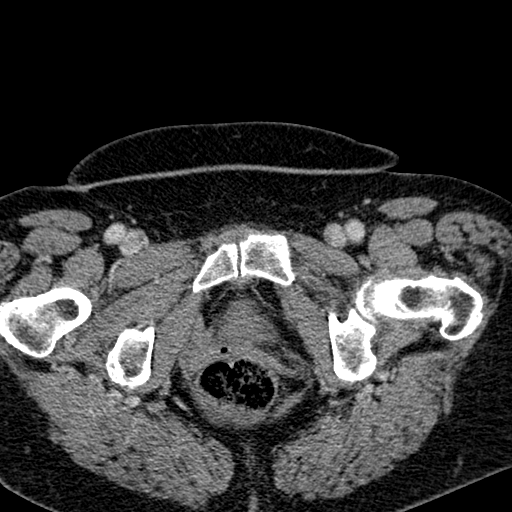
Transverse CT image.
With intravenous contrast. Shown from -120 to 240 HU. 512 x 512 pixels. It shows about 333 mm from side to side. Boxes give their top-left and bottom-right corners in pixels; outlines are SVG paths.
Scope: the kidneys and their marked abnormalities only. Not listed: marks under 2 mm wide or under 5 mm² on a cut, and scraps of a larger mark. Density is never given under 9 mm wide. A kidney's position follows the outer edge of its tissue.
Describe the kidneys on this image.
The slice lies below the level of the kidneys, by roughly 18 cm; no kidney tissue is cut.